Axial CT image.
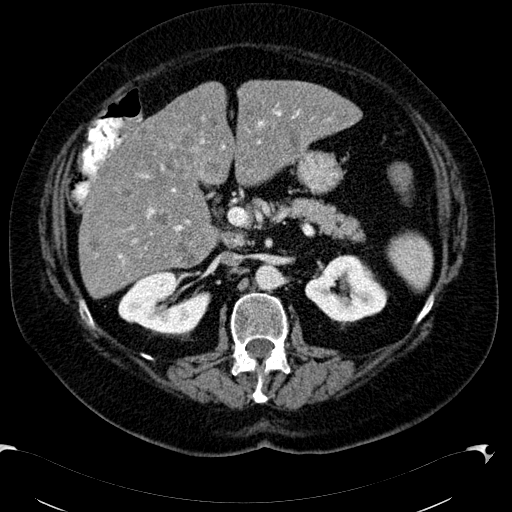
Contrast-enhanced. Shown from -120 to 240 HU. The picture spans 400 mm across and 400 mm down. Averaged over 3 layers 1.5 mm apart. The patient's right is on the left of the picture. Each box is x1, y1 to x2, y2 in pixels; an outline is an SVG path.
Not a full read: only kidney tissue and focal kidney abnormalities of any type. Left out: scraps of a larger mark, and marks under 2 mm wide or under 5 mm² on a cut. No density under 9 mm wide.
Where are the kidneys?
Right kidney tissue: outline M159 274L174 275L175 282L177 285L175 286L173 293L168 298H166L164 301H158L156 303L157 306H163L166 308L178 306L197 293H210V302L206 308L204 316L198 322L195 329L188 334H164L156 332L155 330L147 329L145 326L140 324L129 323L128 321L123 319L118 312V306L120 305V302L122 301L125 294L130 291L134 285L141 280L147 278L148 276Z, at the level of its interpolar region. Left kidney tissue: outline M343 256L355 257L360 261L362 265L369 271L371 278L383 289L385 294V306L383 310L378 314L363 317L362 319L356 321H348L347 323H344L343 321L334 320L326 315L313 301H311L307 297L305 288L308 282H310L312 279L318 278L323 273V271L328 267L330 262Z.
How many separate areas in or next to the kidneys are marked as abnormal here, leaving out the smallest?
None to list on this cut.
The right kidney shows no marked abnormality here.